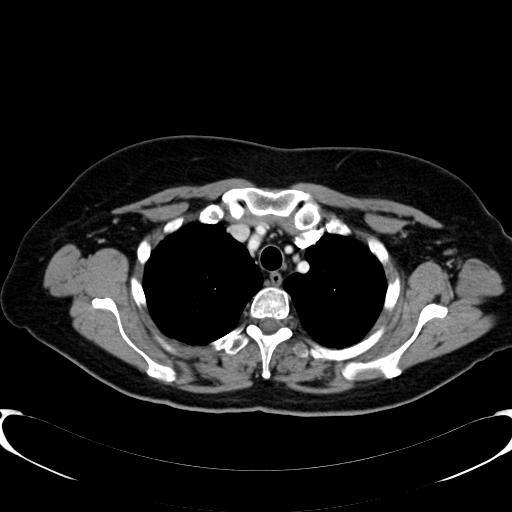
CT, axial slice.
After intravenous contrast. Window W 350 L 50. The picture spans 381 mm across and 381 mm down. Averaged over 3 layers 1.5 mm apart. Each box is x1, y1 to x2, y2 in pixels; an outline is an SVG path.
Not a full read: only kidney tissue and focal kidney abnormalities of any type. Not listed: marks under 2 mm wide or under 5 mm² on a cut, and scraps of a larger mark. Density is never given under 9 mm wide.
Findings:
The slice lies above the level of the kidneys, by about 24 cm; no kidney tissue is cut.